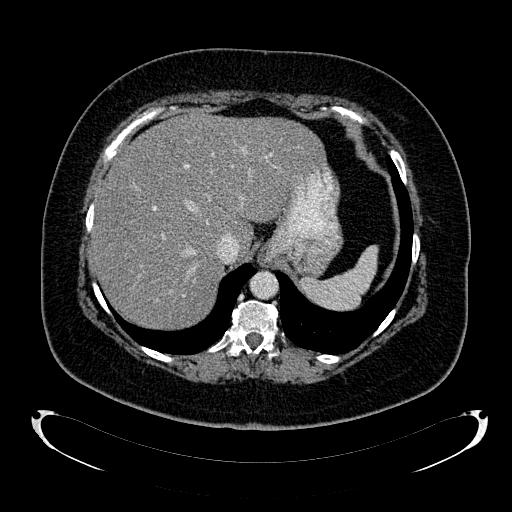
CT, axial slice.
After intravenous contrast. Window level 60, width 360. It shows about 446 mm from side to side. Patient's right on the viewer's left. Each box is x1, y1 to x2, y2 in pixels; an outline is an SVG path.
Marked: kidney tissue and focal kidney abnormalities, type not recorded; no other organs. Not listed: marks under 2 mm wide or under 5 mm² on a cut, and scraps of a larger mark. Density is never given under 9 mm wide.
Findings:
This slice is about 5 cm above the level of the kidneys and shows no kidney.